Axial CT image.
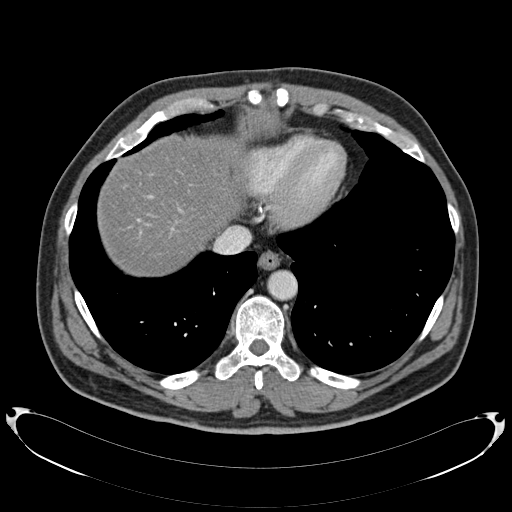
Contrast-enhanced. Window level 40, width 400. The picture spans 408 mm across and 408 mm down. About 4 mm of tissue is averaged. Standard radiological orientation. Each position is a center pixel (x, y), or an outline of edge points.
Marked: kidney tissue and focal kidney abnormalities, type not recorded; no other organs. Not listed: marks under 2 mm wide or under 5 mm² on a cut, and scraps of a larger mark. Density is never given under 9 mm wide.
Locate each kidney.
This slice is roughly 9 cm above the level of the kidneys and shows no kidney.
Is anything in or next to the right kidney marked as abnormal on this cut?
No.
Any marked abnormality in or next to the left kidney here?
No.